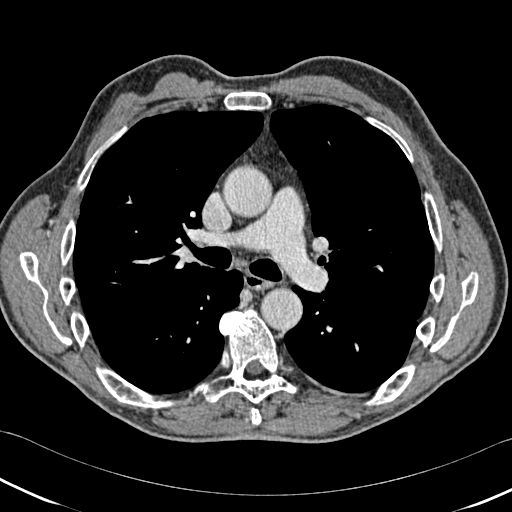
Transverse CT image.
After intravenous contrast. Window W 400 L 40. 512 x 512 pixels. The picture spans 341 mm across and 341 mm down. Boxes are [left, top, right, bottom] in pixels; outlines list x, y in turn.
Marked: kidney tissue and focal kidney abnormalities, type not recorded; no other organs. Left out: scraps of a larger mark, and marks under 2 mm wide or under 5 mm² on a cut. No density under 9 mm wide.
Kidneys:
No kidney is on this slice, which lies roughly 14 cm above the level of the kidneys.